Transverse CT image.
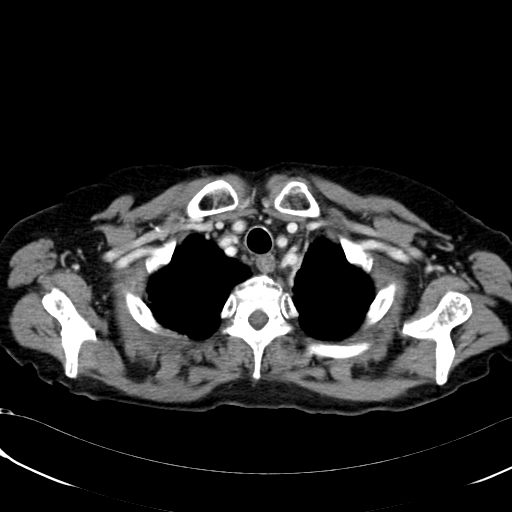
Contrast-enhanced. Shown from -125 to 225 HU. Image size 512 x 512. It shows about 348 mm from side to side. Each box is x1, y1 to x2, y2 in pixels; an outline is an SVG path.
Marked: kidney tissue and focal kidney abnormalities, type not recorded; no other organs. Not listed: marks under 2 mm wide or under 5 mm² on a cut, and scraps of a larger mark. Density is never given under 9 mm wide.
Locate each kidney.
No kidney is on this slice, which lies about 24 cm above the level of the kidneys.
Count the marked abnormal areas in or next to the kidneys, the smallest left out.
None.